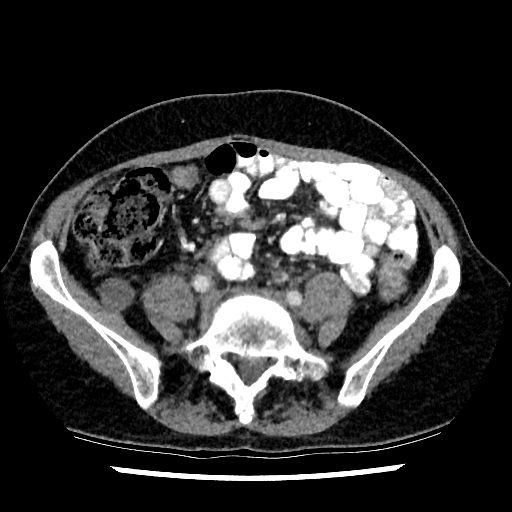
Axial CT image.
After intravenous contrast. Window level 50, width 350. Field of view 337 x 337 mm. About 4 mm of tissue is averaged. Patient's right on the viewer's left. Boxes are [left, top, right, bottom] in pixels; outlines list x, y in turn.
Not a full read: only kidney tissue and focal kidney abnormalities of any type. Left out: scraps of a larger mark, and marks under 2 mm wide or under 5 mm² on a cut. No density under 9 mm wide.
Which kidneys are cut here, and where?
The slice lies below the level of the kidneys, by roughly 5 cm; no kidney tissue is cut.
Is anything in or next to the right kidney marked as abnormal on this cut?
No.
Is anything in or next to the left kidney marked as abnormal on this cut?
No.